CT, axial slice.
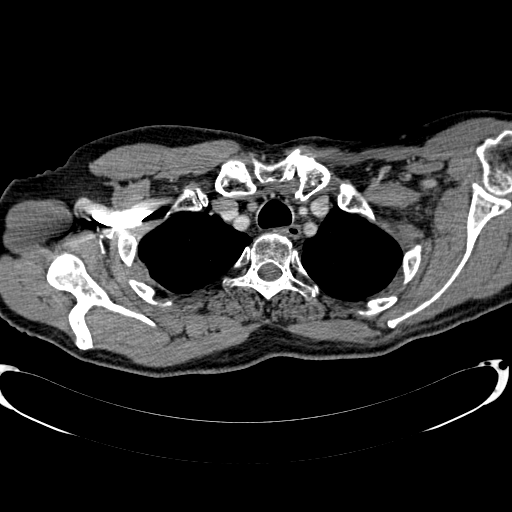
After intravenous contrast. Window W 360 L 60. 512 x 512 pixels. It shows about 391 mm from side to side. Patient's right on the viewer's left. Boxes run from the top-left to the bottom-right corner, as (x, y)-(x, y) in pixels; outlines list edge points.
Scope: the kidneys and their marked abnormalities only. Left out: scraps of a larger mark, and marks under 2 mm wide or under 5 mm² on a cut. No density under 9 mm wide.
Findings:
This slice is about 26 cm above the level of the kidneys and shows no kidney.